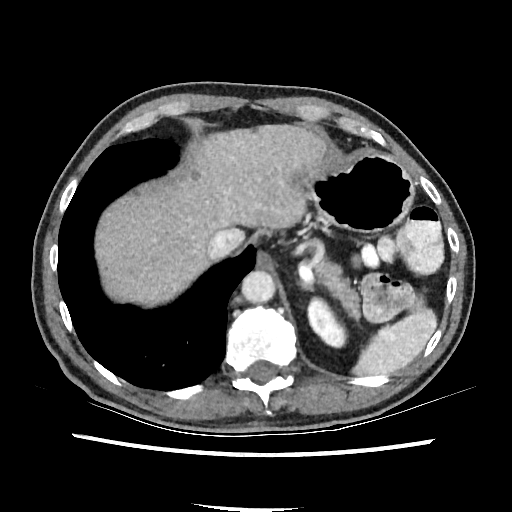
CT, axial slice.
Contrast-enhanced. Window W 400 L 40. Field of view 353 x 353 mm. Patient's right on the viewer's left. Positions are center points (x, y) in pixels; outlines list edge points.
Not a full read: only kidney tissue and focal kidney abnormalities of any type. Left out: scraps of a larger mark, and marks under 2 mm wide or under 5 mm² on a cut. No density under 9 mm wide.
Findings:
No right kidney on this image. Left kidney tissue: outline (313, 299) (323, 300) (331, 309) (331, 311) (334, 313) (335, 318) (339, 322) (339, 324) (344, 328) (345, 342) (341, 347) (332, 347) (331, 345) (326, 344) (321, 337) (313, 331) (312, 326) (310, 325) (309, 322) (309, 316) (307, 315) (309, 303); the slice crosses its upper third.
No focal abnormality is recorded in the left kidney on this cut.